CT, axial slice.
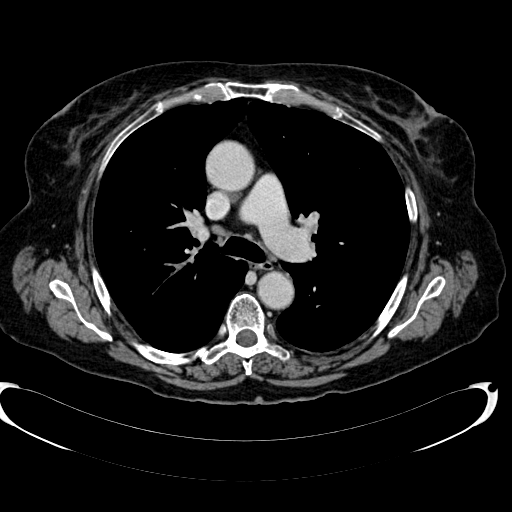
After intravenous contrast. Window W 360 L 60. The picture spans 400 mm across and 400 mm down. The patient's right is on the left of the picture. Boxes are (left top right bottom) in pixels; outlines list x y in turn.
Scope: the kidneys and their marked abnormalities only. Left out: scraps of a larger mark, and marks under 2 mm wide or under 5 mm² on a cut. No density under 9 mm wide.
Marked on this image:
This slice is roughly 18 cm above the level of the kidneys and shows no kidney.